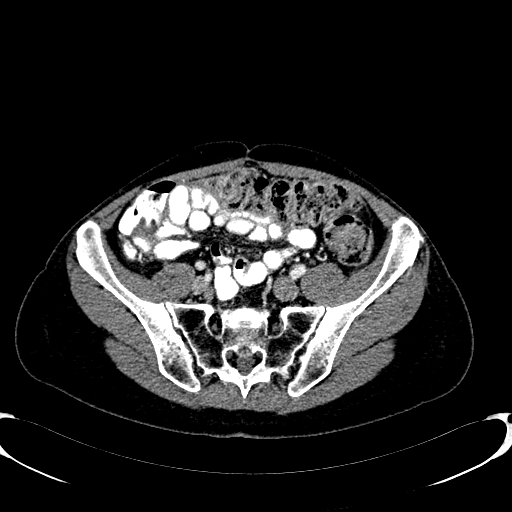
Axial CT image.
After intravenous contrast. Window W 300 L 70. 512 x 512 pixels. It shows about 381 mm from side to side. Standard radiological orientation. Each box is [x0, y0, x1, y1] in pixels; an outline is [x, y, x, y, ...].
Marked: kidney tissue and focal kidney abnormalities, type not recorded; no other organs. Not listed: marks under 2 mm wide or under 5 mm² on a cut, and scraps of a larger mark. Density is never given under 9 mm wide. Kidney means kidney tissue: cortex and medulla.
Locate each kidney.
The slice lies below the level of the kidneys, by about 9 cm; no kidney tissue is cut.
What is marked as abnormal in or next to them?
None.